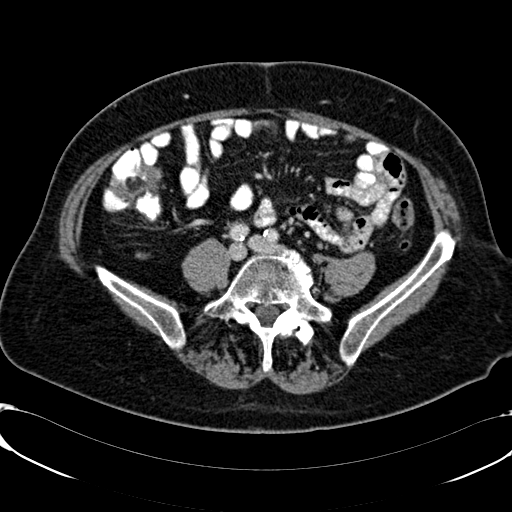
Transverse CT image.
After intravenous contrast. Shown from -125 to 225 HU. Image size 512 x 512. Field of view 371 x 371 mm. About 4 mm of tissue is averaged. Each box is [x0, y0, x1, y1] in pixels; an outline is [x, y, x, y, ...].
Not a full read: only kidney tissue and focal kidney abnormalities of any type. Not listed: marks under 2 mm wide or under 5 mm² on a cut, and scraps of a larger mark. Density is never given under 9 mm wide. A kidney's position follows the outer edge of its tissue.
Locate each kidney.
The slice lies below the level of the kidneys, by roughly 3 cm; no kidney tissue is cut.
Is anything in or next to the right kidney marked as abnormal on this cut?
No.
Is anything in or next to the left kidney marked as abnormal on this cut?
No.